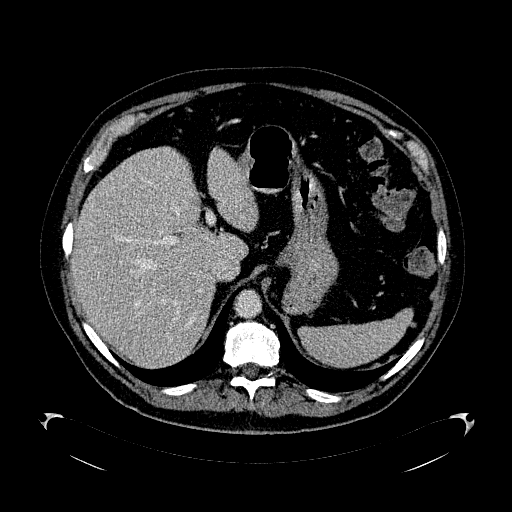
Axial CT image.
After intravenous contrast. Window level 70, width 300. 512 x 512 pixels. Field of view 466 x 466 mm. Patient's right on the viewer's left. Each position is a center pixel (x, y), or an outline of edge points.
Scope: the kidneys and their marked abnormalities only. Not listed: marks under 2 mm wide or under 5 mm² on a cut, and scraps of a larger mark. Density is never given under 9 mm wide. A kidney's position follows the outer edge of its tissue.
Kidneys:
This slice is about 5 cm above the level of the kidneys and shows no kidney.